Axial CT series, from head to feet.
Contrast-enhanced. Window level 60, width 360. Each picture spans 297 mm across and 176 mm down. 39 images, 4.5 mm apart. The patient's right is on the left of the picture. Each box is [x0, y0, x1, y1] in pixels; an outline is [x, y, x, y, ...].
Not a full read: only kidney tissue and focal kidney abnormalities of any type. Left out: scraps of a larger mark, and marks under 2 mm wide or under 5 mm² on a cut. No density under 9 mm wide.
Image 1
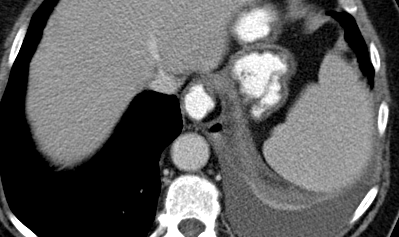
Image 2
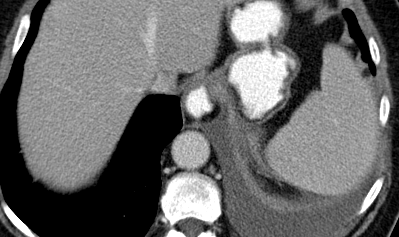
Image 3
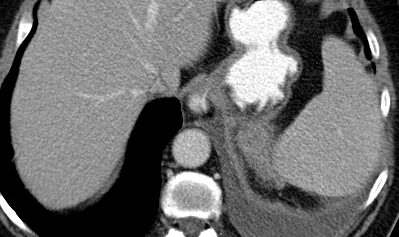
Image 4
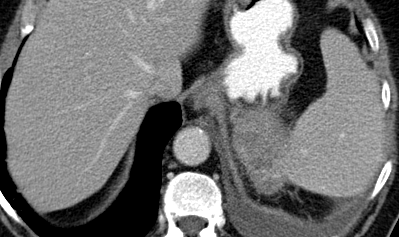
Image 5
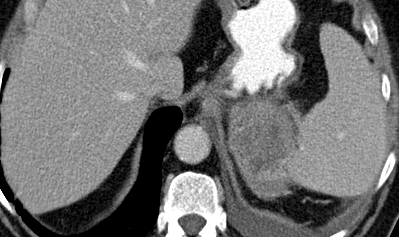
On the left, a mass goes on past image 5.
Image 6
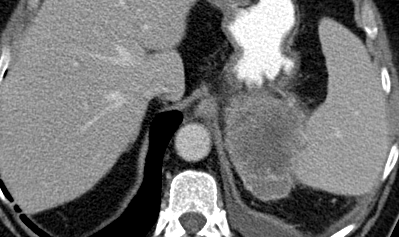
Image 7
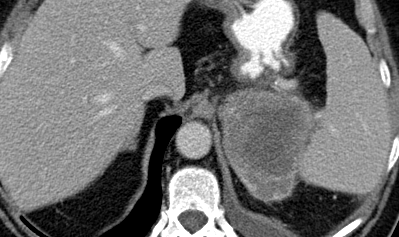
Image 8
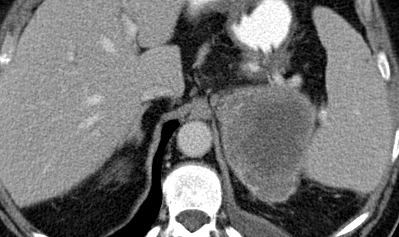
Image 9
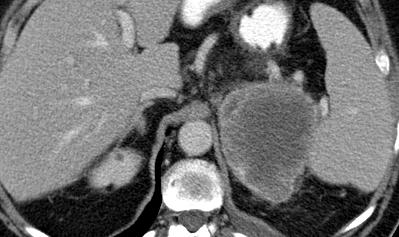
Right kidney: first seen on image 8. An abnormality on the right continues beyond image 9. On the left, a mass goes on past image 9.
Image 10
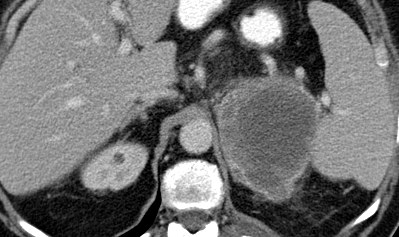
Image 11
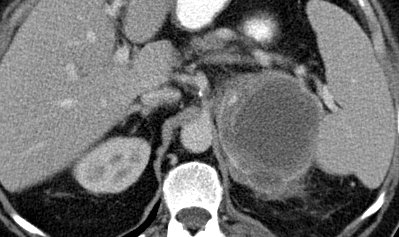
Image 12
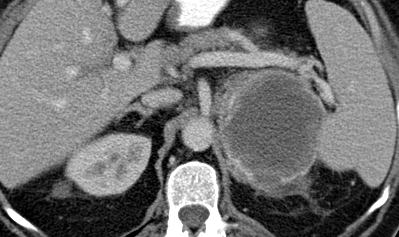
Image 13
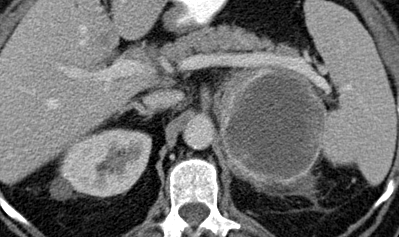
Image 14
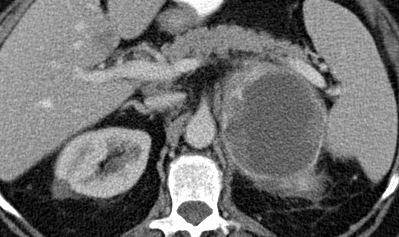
The left kidney comes into view on image 14. Image 12: right kidney [65, 131, 153, 197]. Abnormality of the right kidney, upper third, 0.8 x 0.7 cm, on images 9 to 10, widest on image 10 at [114, 152, 126, 164]. The right kidney has an abnormality of 1.7 x 1.5 cm, posterolateral upper third, seen from image 12 to 14; on image 13 it is at [50, 176, 73, 200]; average density 25 HU, lower than the kidney tissue beside it (about 125 HU). A mass on the left continues beyond image 14.
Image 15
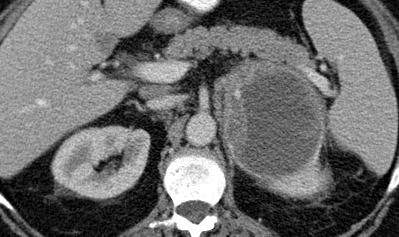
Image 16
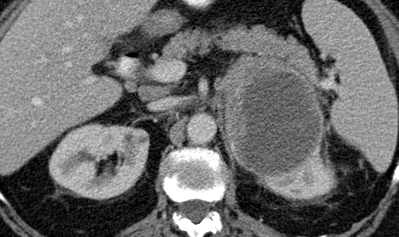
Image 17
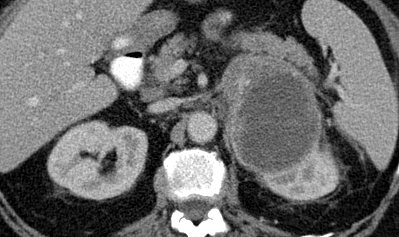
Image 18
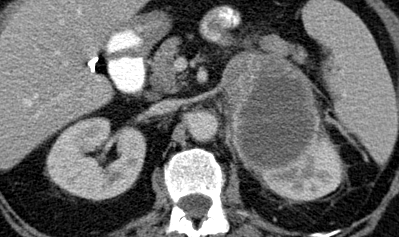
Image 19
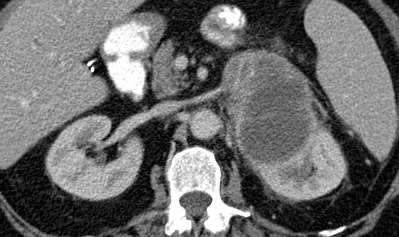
On image 18, right kidney [44, 116, 148, 202] and left kidney outline [315, 141, 326, 141, 331, 147, 333, 147, 334, 151, 337, 153, 339, 157, 339, 160, 341, 161, 342, 180, 339, 186, 333, 192, 319, 199, 308, 200, 307, 202, 295, 202, 294, 200, 283, 198, 282, 196, 276, 194, 266, 186, 262, 178, 262, 173, 296, 160, 306, 150, 307, 147, 311, 143, 314, 143]. The right kidney has an abnormality of 0.7 x 0.6 cm, anteromedial part, at the junction of the middle third and upper third, on image 16 at [123, 131, 134, 141]. The right kidney has an abnormality of 0.7 x 0.6 cm, medial part, at the junction of the middle third and upper third, on image 16 at [138, 134, 149, 145]. A mass on the left continues beyond image 19.
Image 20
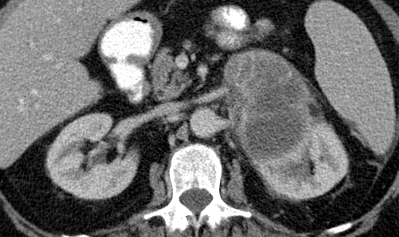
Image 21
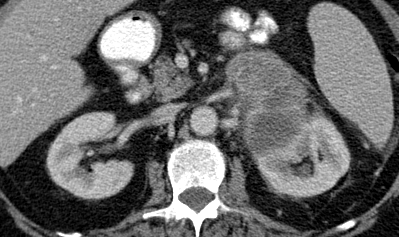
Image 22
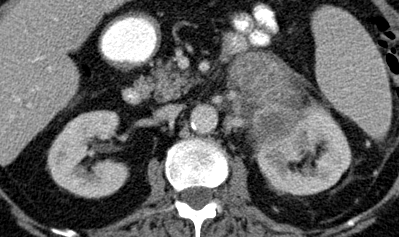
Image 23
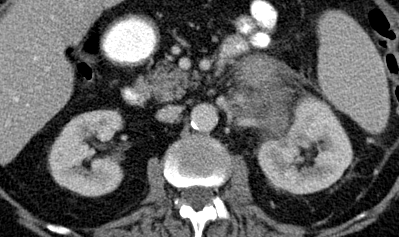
On image 23, right kidney [47, 108, 125, 198] and left kidney outline [303, 100, 317, 101, 320, 104, 326, 106, 334, 114, 339, 123, 341, 124, 341, 126, 344, 128, 346, 135, 348, 136, 350, 141, 350, 146, 352, 147, 352, 163, 346, 169, 341, 178, 333, 186, 326, 188, 325, 190, 311, 192, 310, 194, 292, 194, 291, 192, 282, 190, 281, 188, 275, 186, 267, 178, 262, 168, 260, 167, 258, 152, 260, 147, 266, 141, 278, 140, 281, 144, 284, 145, 289, 145, 291, 143, 291, 125, 294, 123, 295, 120, 296, 106, 300, 104]. A mass on the left continues beyond image 23.
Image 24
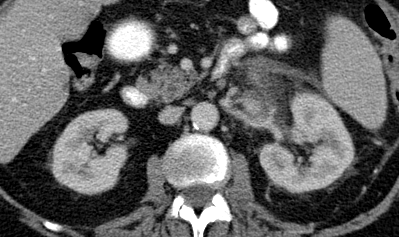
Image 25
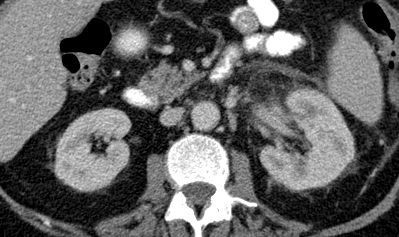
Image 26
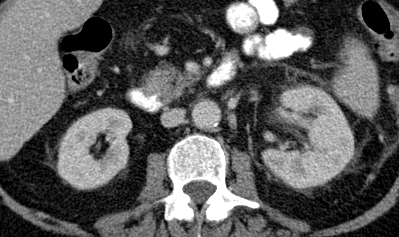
On image 26, right kidney [57, 106, 134, 190] and left kidney [261, 86, 356, 190]. 9.0 x 7.7 cm mass next to the left kidney, on images 2 to 24, widest on image 12 at outline [262, 69, 273, 69, 282, 71, 306, 84, 319, 102, 323, 111, 323, 120, 316, 144, 315, 155, 309, 168, 306, 172, 287, 184, 273, 190, 261, 190, 253, 187, 249, 183, 248, 179, 243, 172, 230, 159, 226, 152, 219, 132, 219, 118, 226, 92, 231, 85, 240, 77, 253, 71, 258, 71]; more likely adrenal than renal; attenuation near 30 HU.
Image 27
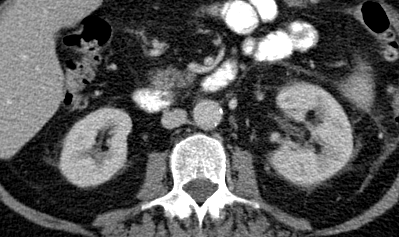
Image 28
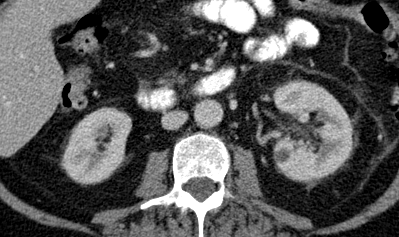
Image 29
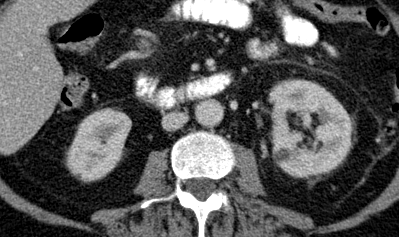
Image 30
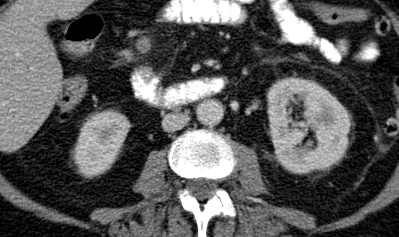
On image 28, right kidney [61, 106, 134, 186] and left kidney outline [296, 81, 310, 82, 311, 84, 321, 86, 322, 88, 327, 90, 348, 113, 350, 124, 352, 125, 353, 151, 349, 159, 333, 174, 328, 175, 325, 178, 312, 179, 309, 182, 299, 182, 298, 180, 288, 178, 276, 167, 276, 162, 281, 163, 289, 159, 288, 151, 282, 150, 276, 155, 274, 153, 275, 144, 278, 141, 295, 140, 295, 148, 297, 149, 301, 147, 307, 149, 308, 151, 314, 153, 320, 151, 323, 146, 323, 142, 318, 133, 318, 129, 323, 126, 323, 117, 320, 113, 318, 113, 316, 110, 314, 110, 313, 112, 282, 112, 275, 104, 275, 90, 280, 86]. Abnormality of the left kidney, 1.4 x 0.9 cm, on images 28 to 29, widest on image 29 at [271, 148, 291, 163]; attenuation near 20 HU, close to water in density. Right renal abnormality, on image 29 at [76, 173, 82, 180]; smaller than 5 mm in this plane.
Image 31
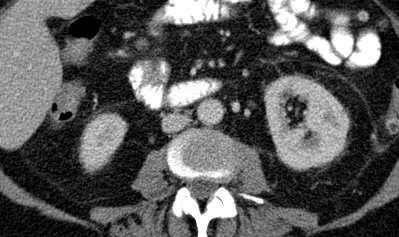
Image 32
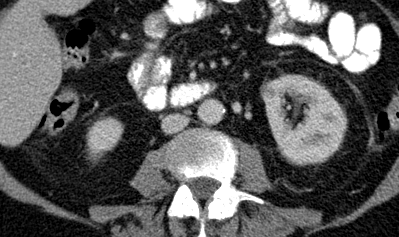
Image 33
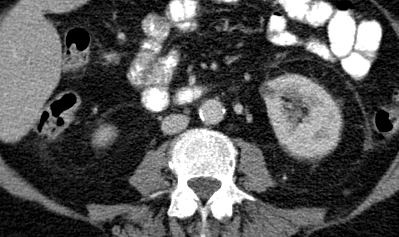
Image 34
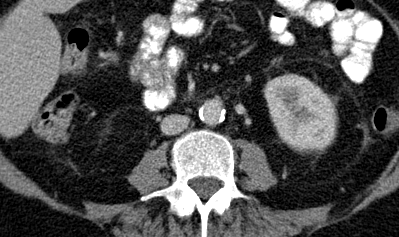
Image 32: right kidney [86, 115, 125, 162] and left kidney [261, 72, 350, 168]. Abnormality of the left kidney, 1.5 x 1.0 cm, on images 32 to 33, widest on image 33 at [258, 82, 276, 100]; mean about 25 HU, darker than the nearby kidney tissue (about 115 HU). Right kidney: last seen on image 33.
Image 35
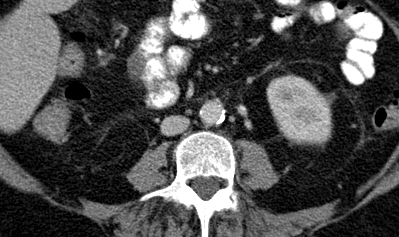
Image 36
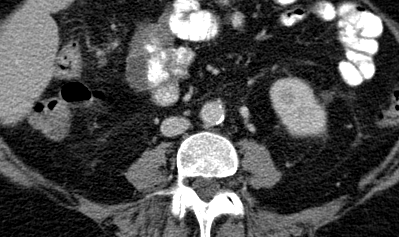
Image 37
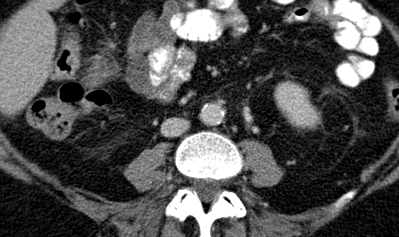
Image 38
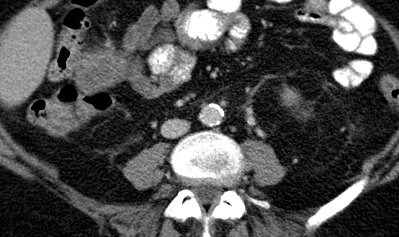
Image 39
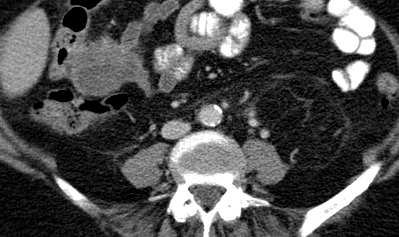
On image 36, left kidney [269, 75, 329, 138]. Images 35 to 39: no abnormality recorded. Left kidney: last seen on image 38.
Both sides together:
Right kidney: about 12 cm long, about 230 mL of kidney tissue, five marked abnormalities.
Left kidney: about 230 mL of kidney tissue, two marked abnormalities, not counting the mass next to it (more likely adrenal than renal).